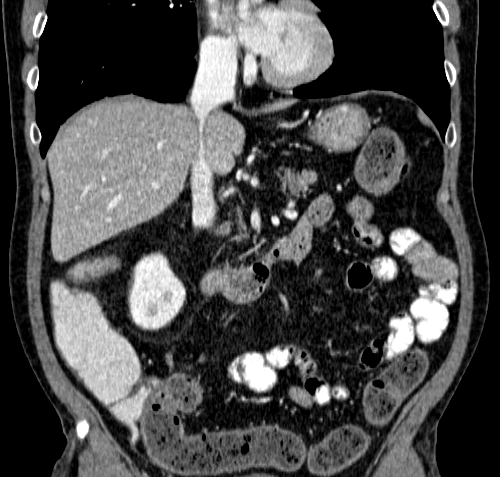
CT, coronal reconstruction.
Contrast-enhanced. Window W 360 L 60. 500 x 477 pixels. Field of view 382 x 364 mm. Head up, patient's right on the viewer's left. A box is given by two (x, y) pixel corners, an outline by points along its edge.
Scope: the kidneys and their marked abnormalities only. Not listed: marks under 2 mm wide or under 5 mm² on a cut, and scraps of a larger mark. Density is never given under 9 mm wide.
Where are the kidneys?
The right renal parenchyma is at (127, 253)-(187, 332). The left kidney is not seen on this cut.
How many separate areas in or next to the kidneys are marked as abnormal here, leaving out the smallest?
None to list on this cut.